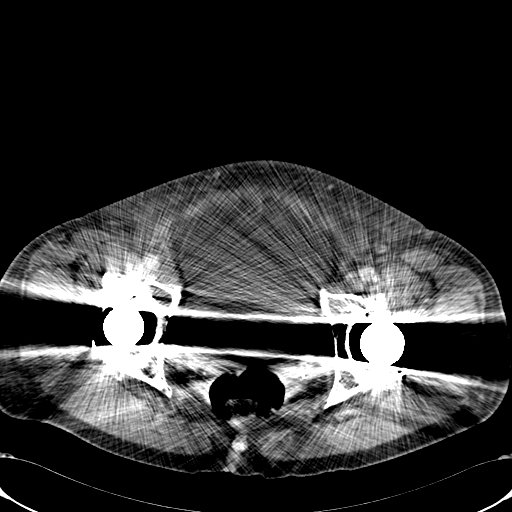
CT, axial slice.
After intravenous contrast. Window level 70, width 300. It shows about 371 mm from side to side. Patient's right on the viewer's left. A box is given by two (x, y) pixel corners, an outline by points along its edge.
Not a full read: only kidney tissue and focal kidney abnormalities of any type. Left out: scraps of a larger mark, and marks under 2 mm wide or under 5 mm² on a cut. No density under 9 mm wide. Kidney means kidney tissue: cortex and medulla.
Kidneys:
The slice lies below the level of the kidneys, by roughly 15 cm; no kidney tissue is cut.